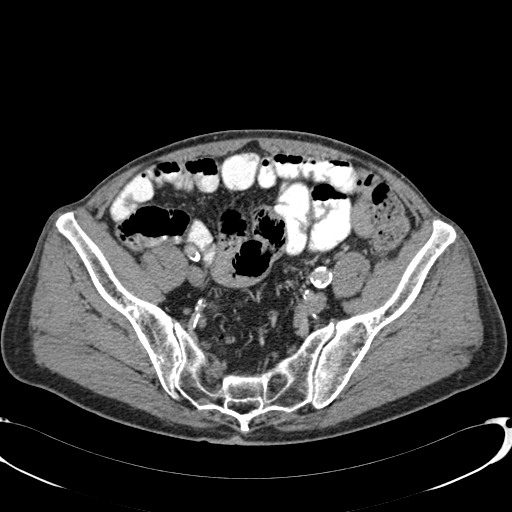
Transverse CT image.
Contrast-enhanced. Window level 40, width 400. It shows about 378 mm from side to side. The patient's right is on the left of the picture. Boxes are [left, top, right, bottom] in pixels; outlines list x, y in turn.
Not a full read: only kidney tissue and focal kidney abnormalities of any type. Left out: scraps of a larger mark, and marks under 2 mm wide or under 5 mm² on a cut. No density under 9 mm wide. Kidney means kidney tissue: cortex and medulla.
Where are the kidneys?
This slice is roughly 6 cm below the level of the kidneys and shows no kidney.
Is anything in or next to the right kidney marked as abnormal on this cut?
No.
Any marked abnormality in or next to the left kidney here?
No.